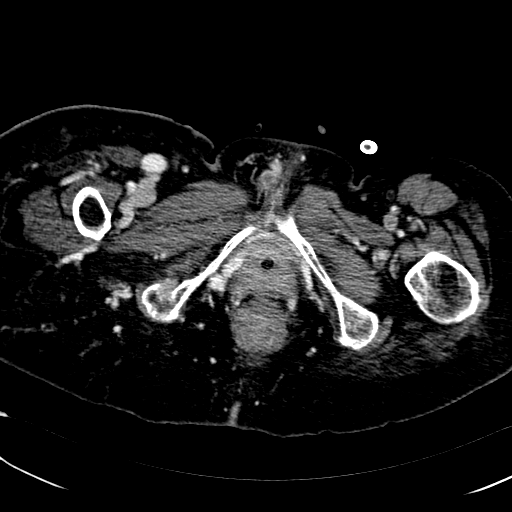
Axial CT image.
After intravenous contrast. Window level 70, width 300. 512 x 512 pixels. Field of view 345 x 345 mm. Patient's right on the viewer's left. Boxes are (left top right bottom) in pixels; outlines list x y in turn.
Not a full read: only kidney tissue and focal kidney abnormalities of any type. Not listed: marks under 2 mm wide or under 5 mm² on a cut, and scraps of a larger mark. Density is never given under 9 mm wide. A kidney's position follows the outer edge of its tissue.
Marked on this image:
The slice lies below the level of the kidney, by roughly 23 cm; no kidney tissue is cut.